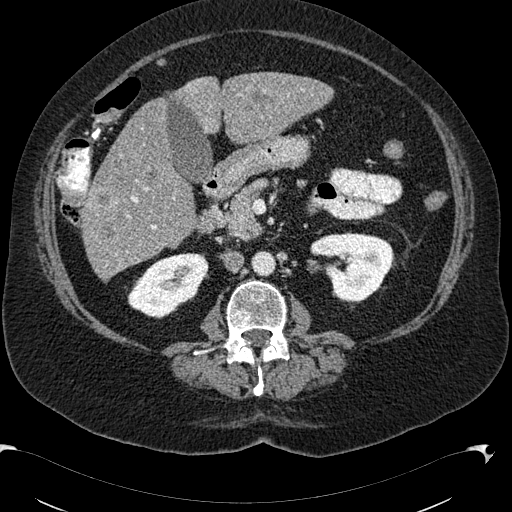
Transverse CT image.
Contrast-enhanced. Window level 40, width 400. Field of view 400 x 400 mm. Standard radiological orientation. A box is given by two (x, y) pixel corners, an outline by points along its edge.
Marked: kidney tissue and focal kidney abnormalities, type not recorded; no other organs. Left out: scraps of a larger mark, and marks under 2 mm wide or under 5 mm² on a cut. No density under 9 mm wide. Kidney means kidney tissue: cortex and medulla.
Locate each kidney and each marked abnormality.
Right kidney (127, 252)-(210, 319), at the level of its lower pole. Left kidney (309, 232)-(394, 303).
No lesion is recorded in either kidney on this cut.